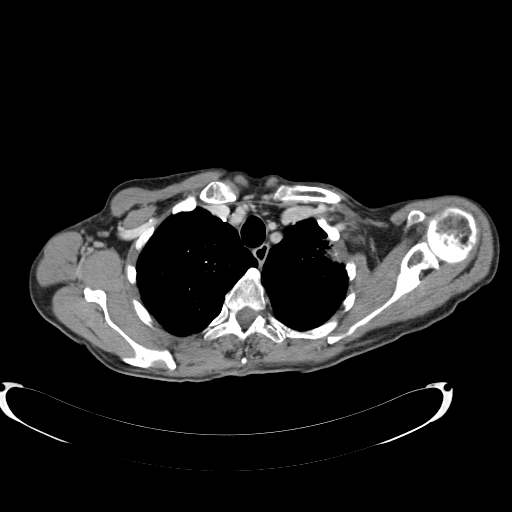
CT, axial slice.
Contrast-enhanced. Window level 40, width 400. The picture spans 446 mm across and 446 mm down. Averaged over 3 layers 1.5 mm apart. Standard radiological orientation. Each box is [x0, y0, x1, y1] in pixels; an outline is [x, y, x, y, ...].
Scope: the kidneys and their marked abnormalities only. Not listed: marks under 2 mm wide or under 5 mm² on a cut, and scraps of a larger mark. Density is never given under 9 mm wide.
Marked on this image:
The slice lies above the level of the kidneys, by about 25 cm; no kidney tissue is cut.